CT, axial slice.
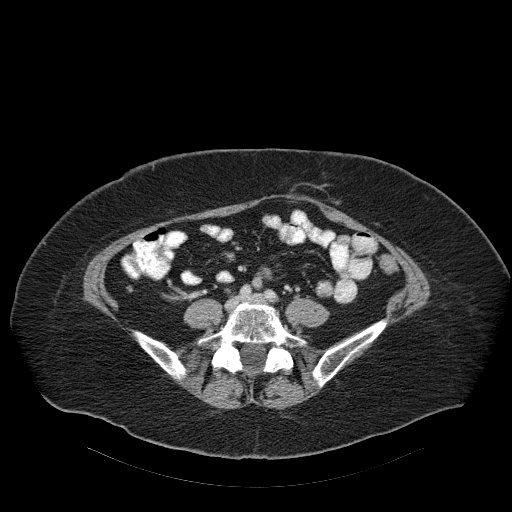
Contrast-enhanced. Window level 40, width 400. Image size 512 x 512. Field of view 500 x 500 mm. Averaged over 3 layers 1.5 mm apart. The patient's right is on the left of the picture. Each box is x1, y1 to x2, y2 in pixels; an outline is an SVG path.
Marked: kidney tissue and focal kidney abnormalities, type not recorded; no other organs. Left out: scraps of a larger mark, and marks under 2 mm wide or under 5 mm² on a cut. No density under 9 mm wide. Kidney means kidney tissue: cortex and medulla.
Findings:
No kidney is on this slice, which lies roughly 6 cm below the level of the kidneys.